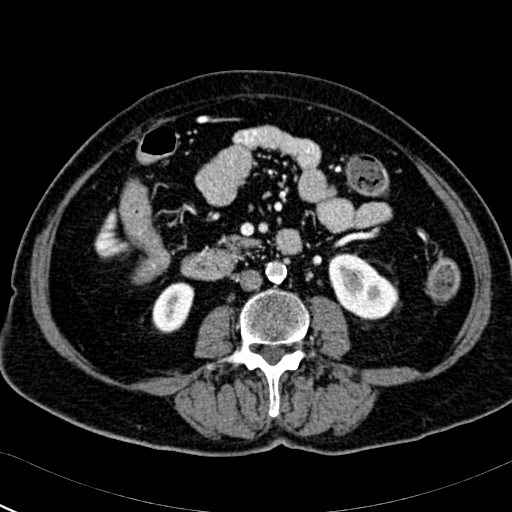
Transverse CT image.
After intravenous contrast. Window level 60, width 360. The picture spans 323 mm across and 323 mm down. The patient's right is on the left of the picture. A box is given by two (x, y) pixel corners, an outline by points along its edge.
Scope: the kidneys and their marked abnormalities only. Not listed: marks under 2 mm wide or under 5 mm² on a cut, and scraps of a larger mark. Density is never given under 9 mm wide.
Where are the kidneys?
Right kidney tissue: outline (174, 284) (187, 284) (193, 290) (193, 298) (189, 314) (185, 322) (174, 331) (165, 332) (154, 323) (153, 314) (157, 300) (164, 292) (174, 286), cut through its lower pole. Left kidney tissue: outline (340, 255) (357, 256) (355, 258) (370, 266) (395, 288) (397, 292) (397, 298) (388, 313) (375, 319) (363, 317) (355, 311) (348, 309) (341, 302) (336, 293) (330, 275) (331, 262), cut through its lower pole.
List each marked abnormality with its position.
No focal abnormality is marked in either kidney on this image.